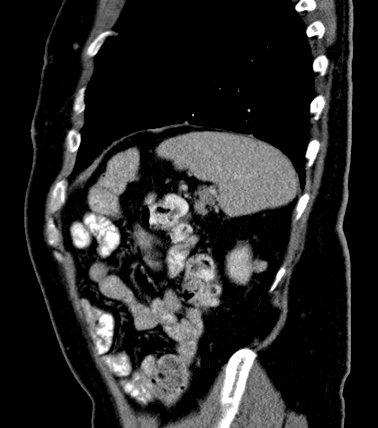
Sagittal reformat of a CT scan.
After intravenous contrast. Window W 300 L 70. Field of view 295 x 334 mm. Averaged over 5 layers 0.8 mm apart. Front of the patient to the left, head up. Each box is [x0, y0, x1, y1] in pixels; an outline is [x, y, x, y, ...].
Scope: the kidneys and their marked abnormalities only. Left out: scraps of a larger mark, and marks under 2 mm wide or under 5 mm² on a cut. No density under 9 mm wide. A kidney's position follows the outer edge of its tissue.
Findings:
Left kidney [226, 244, 254, 283].
1.1 x 0.9 cm abnormality of the left kidney, posterior part, at [252, 261, 267, 273].